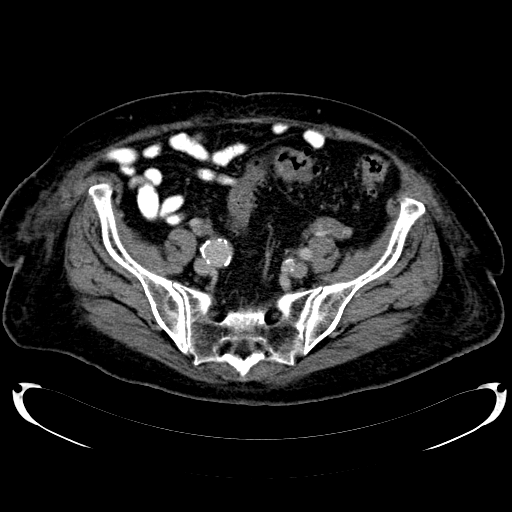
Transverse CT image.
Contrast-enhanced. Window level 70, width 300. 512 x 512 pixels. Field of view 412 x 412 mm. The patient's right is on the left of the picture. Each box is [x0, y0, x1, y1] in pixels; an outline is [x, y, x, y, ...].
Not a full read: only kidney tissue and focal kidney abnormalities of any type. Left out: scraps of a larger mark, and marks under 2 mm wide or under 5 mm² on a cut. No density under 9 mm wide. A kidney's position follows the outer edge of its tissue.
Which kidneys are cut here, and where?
This slice is roughly 8 cm below the level of the kidneys and shows no kidney.
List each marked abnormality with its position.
None.